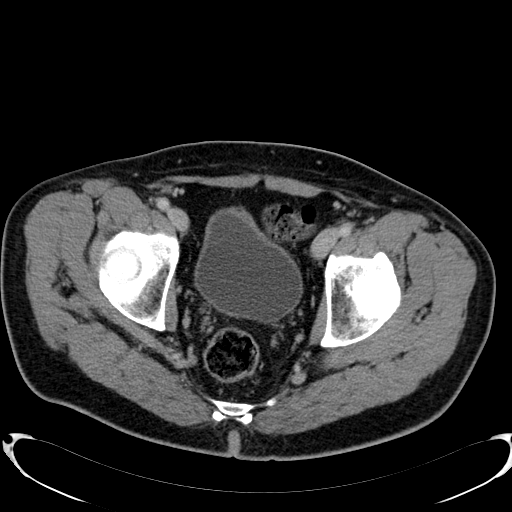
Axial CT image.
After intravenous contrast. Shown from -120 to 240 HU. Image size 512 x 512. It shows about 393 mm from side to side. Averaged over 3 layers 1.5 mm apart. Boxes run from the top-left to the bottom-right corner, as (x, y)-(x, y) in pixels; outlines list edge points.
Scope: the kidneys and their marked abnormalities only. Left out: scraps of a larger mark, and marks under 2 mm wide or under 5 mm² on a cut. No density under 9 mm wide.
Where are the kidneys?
The slice lies below the level of the kidneys, by about 15 cm; no kidney tissue is cut.
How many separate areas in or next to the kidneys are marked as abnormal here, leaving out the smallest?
None.